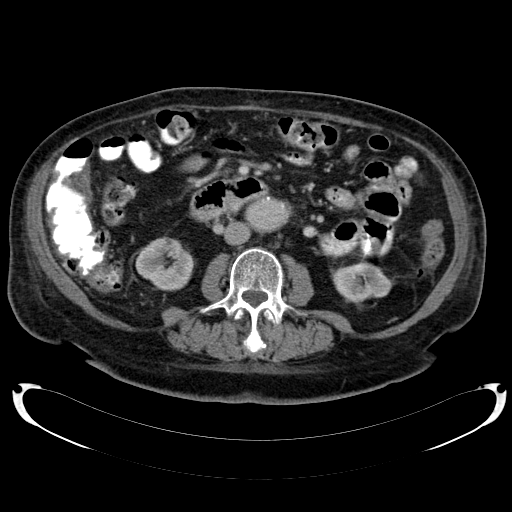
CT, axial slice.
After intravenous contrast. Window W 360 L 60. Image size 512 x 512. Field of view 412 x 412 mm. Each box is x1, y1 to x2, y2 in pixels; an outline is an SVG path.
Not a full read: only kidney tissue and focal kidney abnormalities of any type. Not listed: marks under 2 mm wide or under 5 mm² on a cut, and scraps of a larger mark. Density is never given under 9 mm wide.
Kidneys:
Right kidney tissue: x1=134 y1=236 x2=195 y2=293, at the level of its lower third. The left renal parenchyma is at x1=331 y1=260 x2=395 y2=305, cut through its lower third.
7 by 4 mm focal lesion of the right kidney, anterior part, at x1=164 y1=236 x2=172 y2=245. Left renal focal lesion, at x1=366 y1=266 x2=375 y2=274; seen only at its margin on this cut. 5 by 5 mm focal lesion of the left kidney, posterolateral part, at x1=369 y1=292 x2=377 y2=300.